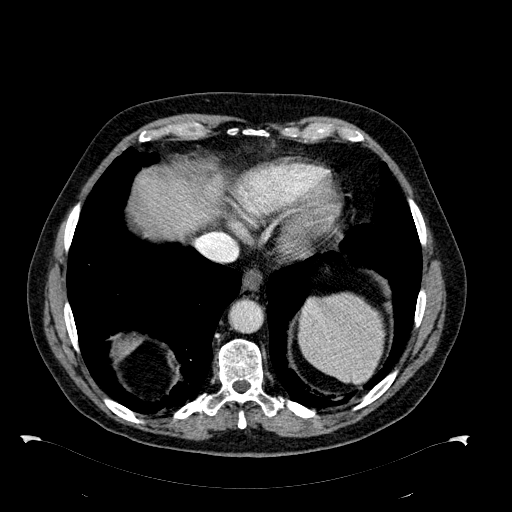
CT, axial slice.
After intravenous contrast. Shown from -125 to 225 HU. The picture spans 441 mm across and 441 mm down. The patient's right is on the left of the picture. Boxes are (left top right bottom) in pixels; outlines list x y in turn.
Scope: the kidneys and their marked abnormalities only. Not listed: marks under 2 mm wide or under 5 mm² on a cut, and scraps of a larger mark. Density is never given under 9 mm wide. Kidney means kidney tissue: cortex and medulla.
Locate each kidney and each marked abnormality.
This slice is roughly 4 cm above the level of the kidneys and shows no kidney.